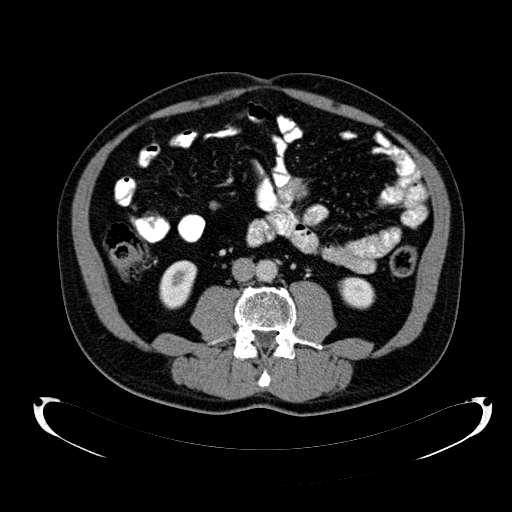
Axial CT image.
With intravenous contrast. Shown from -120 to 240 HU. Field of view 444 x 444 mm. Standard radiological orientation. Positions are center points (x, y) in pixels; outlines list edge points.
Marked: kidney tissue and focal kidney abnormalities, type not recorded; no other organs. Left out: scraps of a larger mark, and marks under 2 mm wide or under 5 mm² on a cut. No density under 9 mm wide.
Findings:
Right kidney tissue: outline (177, 261) (189, 261) (195, 264) (197, 269) (197, 276) (186, 302) (180, 307) (170, 309) (167, 308) (161, 301) (160, 281) (163, 274) (170, 265), at the level of its lower pole. Left kidney tissue: outline (351, 277) (363, 279) (371, 285) (374, 293) (374, 301) (370, 306) (366, 308) (358, 308) (351, 306) (345, 302) (342, 295) (342, 290) (340, 287) (340, 283), cut through its lower pole.
No focal abnormality is marked in either kidney on this image.